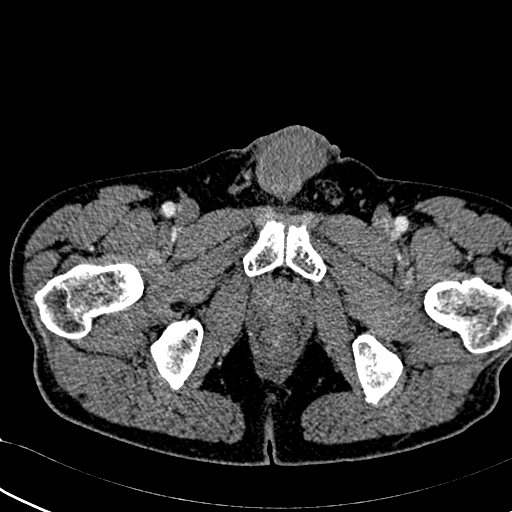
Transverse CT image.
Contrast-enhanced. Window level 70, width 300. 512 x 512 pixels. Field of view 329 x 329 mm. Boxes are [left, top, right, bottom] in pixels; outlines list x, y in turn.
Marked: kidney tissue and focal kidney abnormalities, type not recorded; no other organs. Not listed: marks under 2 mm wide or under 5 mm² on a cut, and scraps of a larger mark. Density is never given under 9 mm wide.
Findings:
This slice is about 21 cm below the level of the kidney and shows no kidney.